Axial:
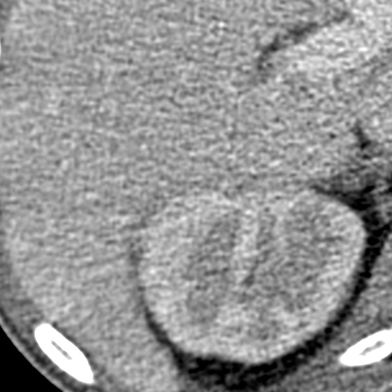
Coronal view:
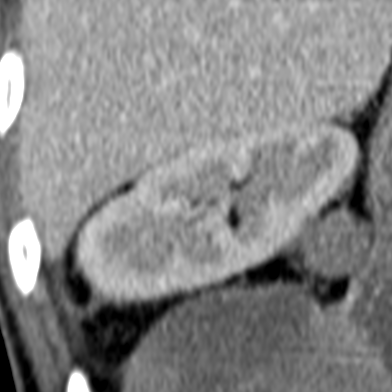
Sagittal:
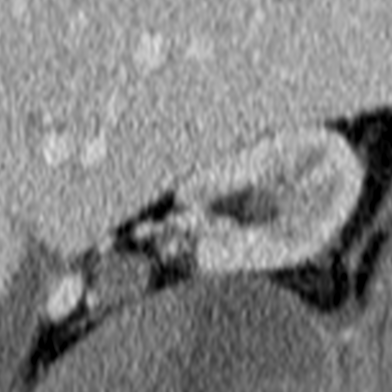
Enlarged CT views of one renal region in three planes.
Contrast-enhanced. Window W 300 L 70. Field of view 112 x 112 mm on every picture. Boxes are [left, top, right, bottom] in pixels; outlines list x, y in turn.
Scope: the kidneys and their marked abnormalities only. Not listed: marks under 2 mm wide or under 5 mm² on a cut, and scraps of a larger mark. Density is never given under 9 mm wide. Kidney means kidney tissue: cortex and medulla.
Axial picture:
Right kidney tissue: outline [195, 189, 208, 191, 212, 194, 249, 194, 262, 189, 307, 189, 317, 194, 324, 194, 327, 199, 334, 199, 340, 202, 343, 207, 352, 209, 356, 213, 356, 218, 361, 223, 366, 238, 366, 249, 361, 252, 361, 264, 356, 267, 353, 285, 348, 288, 345, 298, 341, 300, 335, 314, 328, 318, 328, 322, 324, 327, 319, 327, 315, 334, 303, 338, 300, 344, 291, 348, 289, 352, 283, 353, 278, 358, 265, 363, 234, 363, 230, 360, 223, 360, 220, 355, 200, 355, 177, 342, 171, 329, 161, 321, 161, 316, 156, 313, 153, 300, 146, 293, 146, 288, 143, 285, 143, 278, 138, 275, 138, 267, 143, 264, 143, 251, 146, 248, 143, 228, 146, 225, 146, 218, 151, 215, 156, 203, 169, 199, 172, 194, 187, 194].
No focal abnormality is marked in the right kidney on this image.
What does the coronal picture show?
Right kidney tissue: outline [277, 122, 311, 122, 320, 127, 344, 128, 351, 135, 358, 155, 353, 177, 336, 198, 319, 214, 314, 224, 299, 242, 265, 263, 256, 264, 214, 284, 192, 284, 173, 294, 160, 295, 146, 300, 116, 299, 102, 293, 94, 281, 83, 277, 82, 263, 86, 256, 75, 246, 78, 234, 83, 232, 101, 212, 107, 210, 114, 202, 132, 190, 149, 170, 165, 164, 176, 154, 192, 153, 208, 143, 220, 143, 227, 138, 235, 138].
No focal abnormality is recorded in the right kidney on this cut.
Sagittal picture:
Right kidney tissue: outline [302, 127, 322, 128, 332, 133, 344, 142, 360, 158, 362, 163, 363, 184, 360, 197, 339, 238, 323, 257, 314, 263, 278, 268, 260, 274, 212, 274, 198, 268, 196, 259, 200, 248, 215, 242, 228, 242, 237, 239, 249, 227, 250, 223, 266, 219, 269, 214, 259, 197, 249, 191, 193, 196, 189, 185, 194, 174, 229, 154, 246, 148, 253, 143, 258, 143, 264, 138, 270, 138, 279, 133].
No focal abnormality is recorded in the right kidney on this cut.